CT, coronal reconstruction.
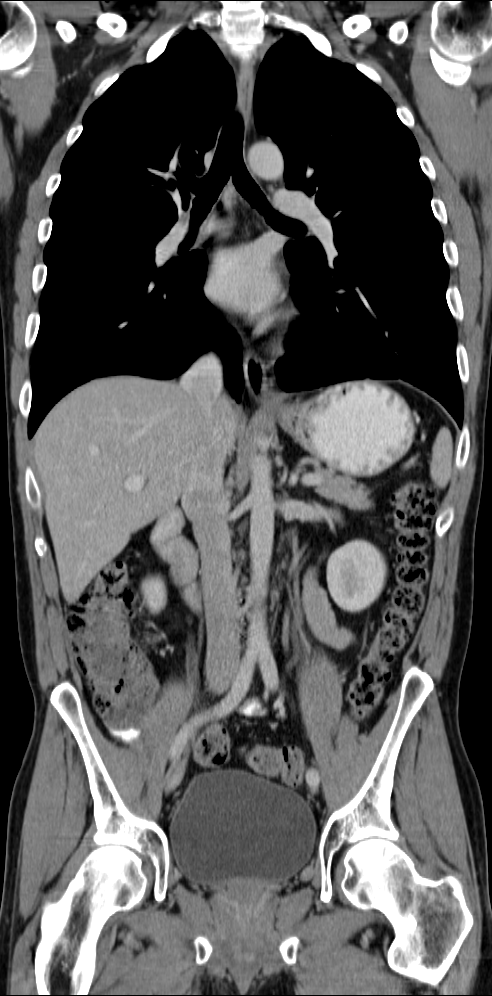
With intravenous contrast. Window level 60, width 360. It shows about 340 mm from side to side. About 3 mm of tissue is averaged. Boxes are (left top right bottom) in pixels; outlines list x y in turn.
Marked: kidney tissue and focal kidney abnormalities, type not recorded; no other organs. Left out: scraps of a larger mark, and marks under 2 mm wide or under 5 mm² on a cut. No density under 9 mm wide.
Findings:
Right kidney tissue: outline (149 576 156 576 160 579 164 586 164 590 166 593 166 603 165 605 163 605 157 611 153 611 149 607 146 599 142 594 142 585 145 579). Left kidney tissue: outline (356 538 372 543 377 547 381 552 381 556 386 566 387 574 383 586 375 599 368 606 361 610 351 612 339 606 331 594 327 578 327 565 330 555 334 551 345 543 350 542).
No abnormality is recorded in either kidney on this cut.